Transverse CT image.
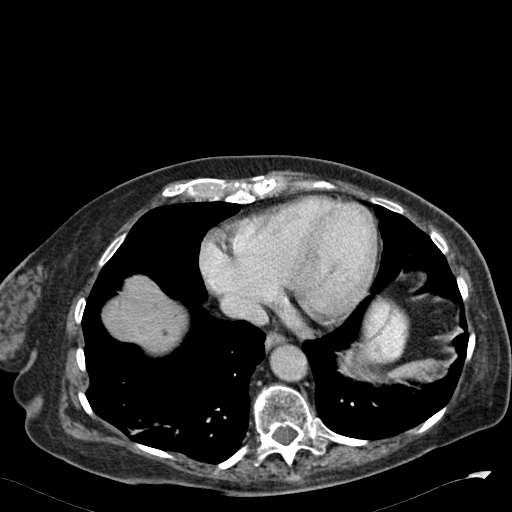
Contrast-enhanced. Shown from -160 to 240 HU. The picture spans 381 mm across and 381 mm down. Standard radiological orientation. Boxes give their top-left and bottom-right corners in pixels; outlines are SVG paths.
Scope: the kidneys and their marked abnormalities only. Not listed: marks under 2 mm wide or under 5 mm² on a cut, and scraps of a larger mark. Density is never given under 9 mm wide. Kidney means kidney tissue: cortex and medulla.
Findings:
The slice lies above the level of the kidneys, by roughly 3 cm; no kidney tissue is cut.